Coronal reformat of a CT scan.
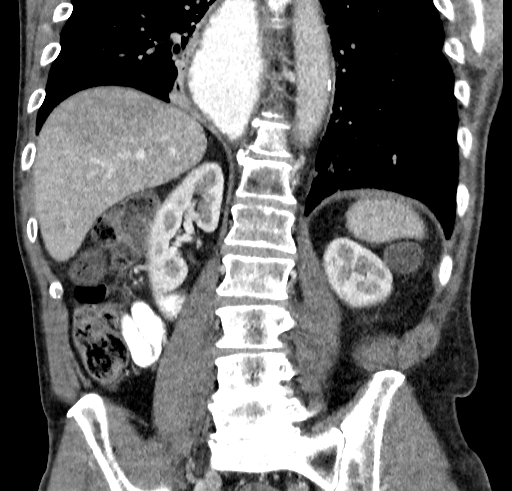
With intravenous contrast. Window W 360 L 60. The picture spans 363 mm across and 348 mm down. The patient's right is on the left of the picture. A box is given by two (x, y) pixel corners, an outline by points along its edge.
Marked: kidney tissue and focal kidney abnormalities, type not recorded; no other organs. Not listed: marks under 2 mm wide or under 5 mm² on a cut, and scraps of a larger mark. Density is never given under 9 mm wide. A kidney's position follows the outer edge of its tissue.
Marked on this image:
Right kidney (146, 161)-(226, 294). Left kidney tissue: (322, 236)-(394, 308).
No focal abnormality is marked in either kidney on this image.